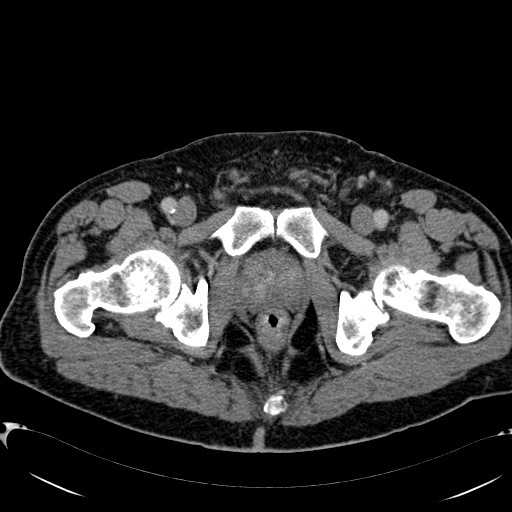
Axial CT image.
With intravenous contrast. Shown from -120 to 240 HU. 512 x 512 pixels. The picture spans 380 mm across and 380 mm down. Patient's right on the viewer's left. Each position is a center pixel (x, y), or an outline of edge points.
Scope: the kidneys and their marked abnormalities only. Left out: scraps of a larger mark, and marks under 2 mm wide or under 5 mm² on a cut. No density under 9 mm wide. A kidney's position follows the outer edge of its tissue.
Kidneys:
The slice lies below the level of the kidney, by about 20 cm; no kidney tissue is cut.